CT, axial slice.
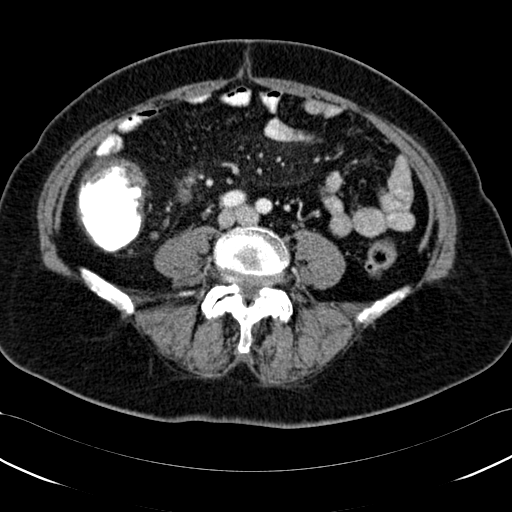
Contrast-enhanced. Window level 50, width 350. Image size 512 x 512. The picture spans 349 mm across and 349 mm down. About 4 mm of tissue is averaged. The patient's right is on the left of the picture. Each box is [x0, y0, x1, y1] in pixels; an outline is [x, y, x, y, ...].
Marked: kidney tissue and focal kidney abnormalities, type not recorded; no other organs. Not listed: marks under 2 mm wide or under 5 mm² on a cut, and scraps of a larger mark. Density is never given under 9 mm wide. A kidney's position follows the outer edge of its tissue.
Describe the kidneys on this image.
This slice is less than 3 cm below the level of the kidneys and shows no kidney.